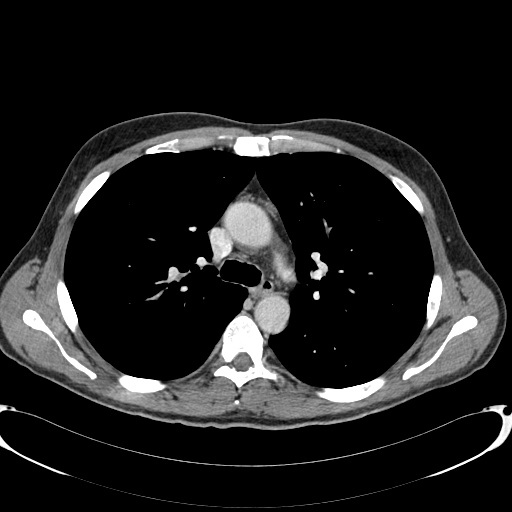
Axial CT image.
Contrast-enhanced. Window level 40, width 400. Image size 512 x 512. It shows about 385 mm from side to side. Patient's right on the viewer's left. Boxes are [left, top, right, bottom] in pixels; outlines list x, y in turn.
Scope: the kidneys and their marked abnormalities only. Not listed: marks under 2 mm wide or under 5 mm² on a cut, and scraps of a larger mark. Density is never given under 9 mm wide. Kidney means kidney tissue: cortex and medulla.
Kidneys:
The slice lies above the level of the kidneys, by roughly 20 cm; no kidney tissue is cut.